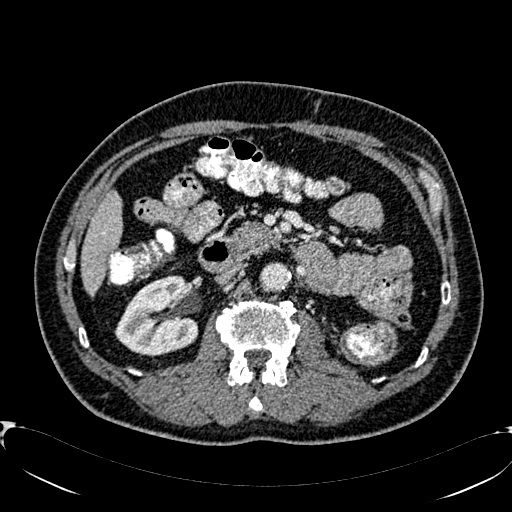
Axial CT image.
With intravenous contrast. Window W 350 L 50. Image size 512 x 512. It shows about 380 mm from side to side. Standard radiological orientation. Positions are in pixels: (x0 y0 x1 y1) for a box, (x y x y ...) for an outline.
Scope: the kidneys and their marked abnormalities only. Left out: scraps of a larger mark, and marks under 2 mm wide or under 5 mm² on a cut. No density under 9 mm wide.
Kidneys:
Right kidney (114 274 200 357); the slice crosses its interpolar region. There is no left kidney.
The right kidney shows no marked focal lesion here.